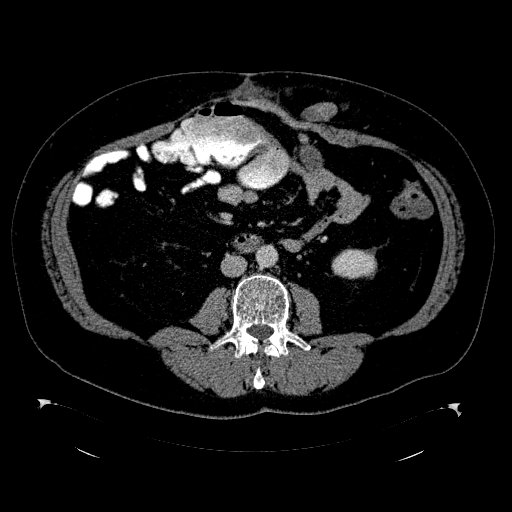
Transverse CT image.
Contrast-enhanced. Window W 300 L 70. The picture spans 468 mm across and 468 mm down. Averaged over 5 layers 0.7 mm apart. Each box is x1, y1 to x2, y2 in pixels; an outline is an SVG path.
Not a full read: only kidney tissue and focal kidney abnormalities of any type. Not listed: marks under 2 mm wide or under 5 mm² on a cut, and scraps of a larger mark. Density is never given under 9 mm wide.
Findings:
No right kidney on this image. The left renal parenchyma is at x1=329 y1=247 x2=380 y2=280, cut through its lower pole.
No abnormality is recorded in the left kidney on this cut.